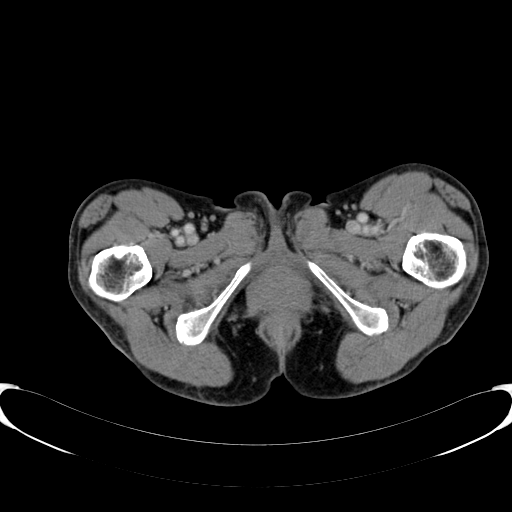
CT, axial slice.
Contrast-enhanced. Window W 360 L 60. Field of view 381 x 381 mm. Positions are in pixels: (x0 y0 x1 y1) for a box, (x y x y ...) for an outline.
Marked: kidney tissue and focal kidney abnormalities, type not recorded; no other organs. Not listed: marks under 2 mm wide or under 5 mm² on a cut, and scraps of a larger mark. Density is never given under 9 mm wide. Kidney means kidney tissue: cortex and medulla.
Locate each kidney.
The slice lies below the level of the kidneys, by roughly 18 cm; no kidney tissue is cut.
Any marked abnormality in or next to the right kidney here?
No.
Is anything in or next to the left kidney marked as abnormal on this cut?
No.